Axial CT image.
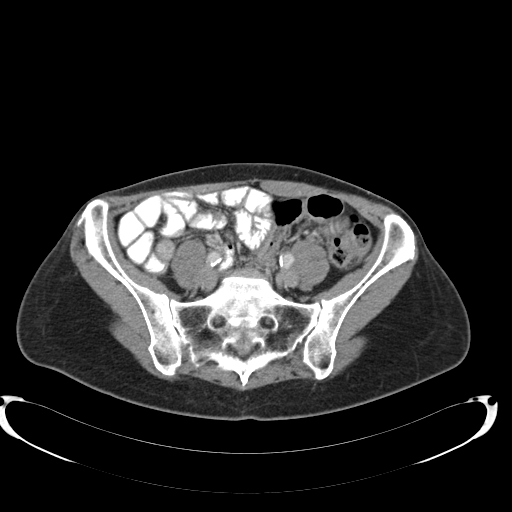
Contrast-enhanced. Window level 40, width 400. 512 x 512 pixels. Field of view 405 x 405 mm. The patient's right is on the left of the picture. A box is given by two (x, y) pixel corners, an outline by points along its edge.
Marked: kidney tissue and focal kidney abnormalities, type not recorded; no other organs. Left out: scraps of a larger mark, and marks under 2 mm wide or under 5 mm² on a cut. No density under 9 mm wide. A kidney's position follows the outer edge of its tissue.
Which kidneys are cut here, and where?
The slice lies below the level of the kidney, by roughly 8 cm; no kidney tissue is cut.
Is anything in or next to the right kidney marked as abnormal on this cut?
No.
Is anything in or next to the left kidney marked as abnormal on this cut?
No.